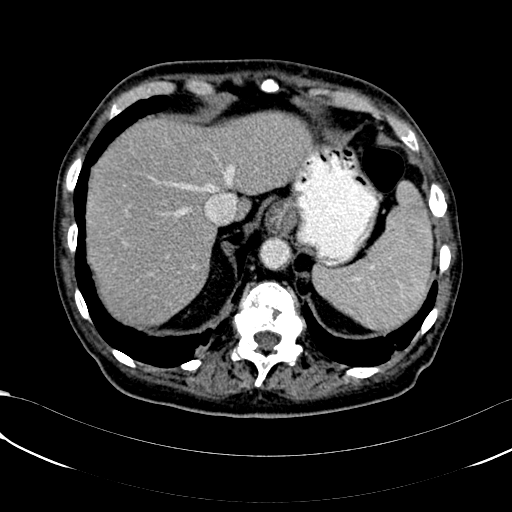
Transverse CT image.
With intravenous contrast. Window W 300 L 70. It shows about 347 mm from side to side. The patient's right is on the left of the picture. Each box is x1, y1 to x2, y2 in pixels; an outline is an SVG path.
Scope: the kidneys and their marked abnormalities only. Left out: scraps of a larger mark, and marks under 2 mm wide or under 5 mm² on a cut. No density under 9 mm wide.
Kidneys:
No kidney is on this slice, which lies less than 3 cm above the level of the kidneys.